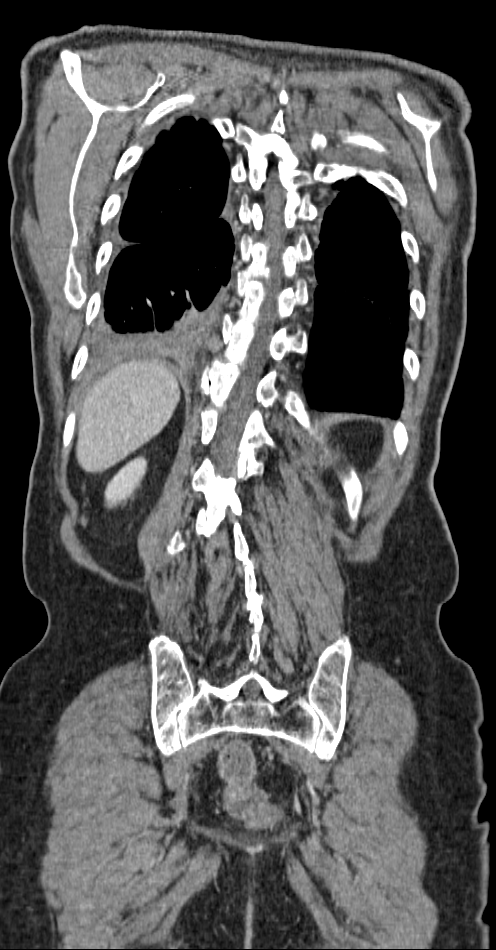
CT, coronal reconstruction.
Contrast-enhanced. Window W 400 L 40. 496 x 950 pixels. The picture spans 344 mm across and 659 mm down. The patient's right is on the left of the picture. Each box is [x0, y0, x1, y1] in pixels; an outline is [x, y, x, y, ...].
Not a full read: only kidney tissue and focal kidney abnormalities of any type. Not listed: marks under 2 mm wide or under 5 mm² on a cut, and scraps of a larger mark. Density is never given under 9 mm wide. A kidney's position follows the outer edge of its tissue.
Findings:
Right kidney [102, 457, 145, 504]. The left kidney is not seen on this cut.
No focal abnormality is marked in the right kidney on this image.